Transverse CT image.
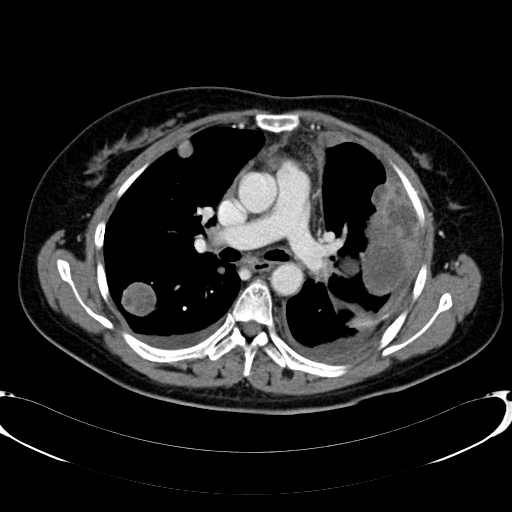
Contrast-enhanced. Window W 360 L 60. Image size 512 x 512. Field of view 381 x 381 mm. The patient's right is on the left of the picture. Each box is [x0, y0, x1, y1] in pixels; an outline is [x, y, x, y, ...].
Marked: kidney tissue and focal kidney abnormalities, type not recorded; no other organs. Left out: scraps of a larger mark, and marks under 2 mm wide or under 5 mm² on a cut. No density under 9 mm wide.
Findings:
This slice is roughly 12 cm above the level of the kidneys and shows no kidney.